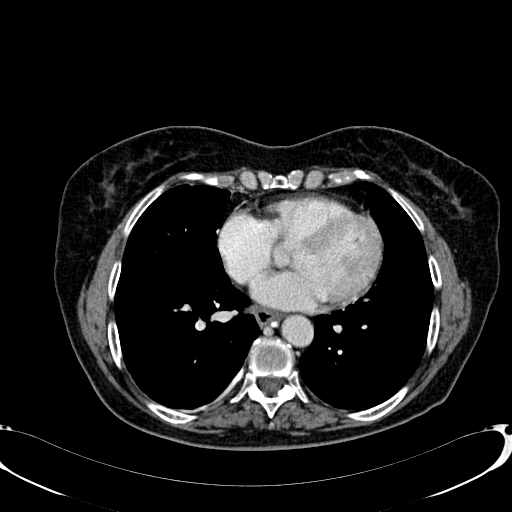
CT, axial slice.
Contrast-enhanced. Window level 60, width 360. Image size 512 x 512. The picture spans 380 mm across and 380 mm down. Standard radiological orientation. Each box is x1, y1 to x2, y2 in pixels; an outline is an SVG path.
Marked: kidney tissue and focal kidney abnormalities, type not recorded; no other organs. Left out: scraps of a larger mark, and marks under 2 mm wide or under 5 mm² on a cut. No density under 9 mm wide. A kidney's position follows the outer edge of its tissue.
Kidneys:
The slice lies above the level of the kidneys, by about 9 cm; no kidney tissue is cut.